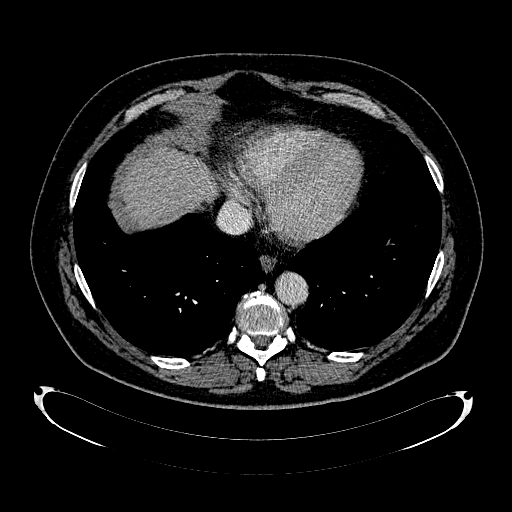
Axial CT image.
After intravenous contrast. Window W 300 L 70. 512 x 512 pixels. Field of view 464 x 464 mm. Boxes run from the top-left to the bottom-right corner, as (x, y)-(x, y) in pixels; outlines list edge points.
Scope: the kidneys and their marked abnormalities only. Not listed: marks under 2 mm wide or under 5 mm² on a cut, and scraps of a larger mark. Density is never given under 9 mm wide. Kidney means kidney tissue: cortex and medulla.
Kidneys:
The slice lies above the level of the kidneys, by about 7 cm; no kidney tissue is cut.